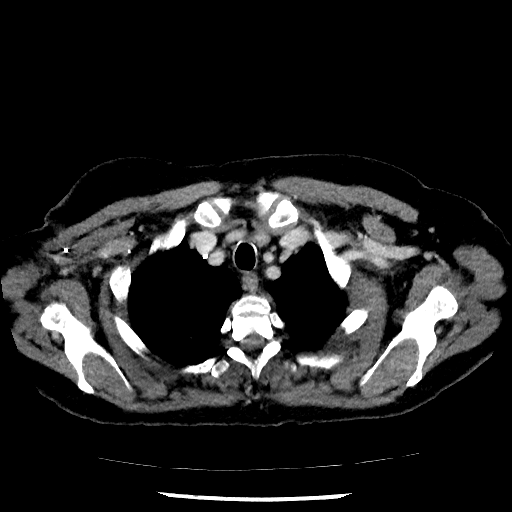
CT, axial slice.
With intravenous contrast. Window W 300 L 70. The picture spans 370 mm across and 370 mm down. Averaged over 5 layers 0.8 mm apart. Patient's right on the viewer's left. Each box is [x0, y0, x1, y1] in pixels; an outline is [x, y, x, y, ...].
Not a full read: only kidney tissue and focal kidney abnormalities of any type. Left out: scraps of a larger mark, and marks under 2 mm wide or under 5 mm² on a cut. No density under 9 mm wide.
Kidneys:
No kidney is on this slice, which lies roughly 25 cm above the level of the kidneys.